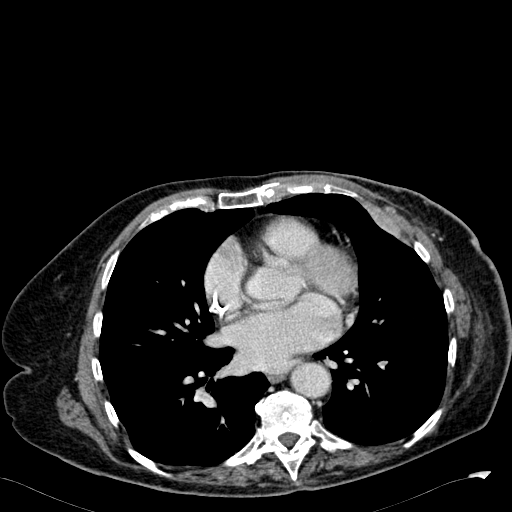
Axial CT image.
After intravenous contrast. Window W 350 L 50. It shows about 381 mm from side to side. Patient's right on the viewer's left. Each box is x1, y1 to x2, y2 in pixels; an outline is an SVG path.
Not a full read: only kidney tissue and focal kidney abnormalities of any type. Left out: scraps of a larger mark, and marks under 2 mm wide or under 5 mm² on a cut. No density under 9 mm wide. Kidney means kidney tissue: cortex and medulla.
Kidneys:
The slice lies above the level of the kidneys, by roughly 7 cm; no kidney tissue is cut.